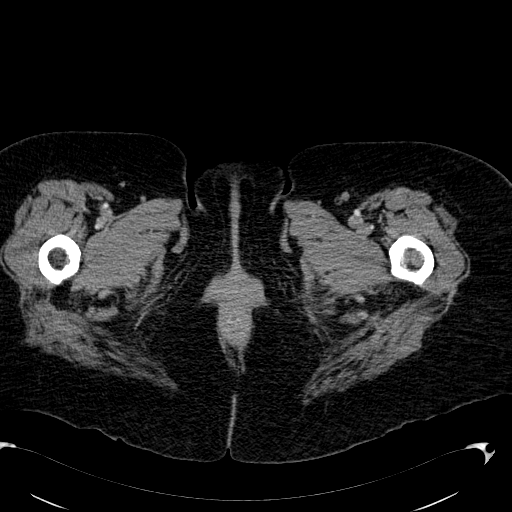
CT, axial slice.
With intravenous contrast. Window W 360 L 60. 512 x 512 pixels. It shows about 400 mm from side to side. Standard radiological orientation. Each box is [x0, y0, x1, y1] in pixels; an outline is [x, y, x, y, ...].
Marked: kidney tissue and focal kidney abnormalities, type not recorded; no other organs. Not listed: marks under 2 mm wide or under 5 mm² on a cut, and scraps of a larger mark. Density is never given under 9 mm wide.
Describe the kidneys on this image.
This slice is about 25 cm below the level of the kidneys and shows no kidney.